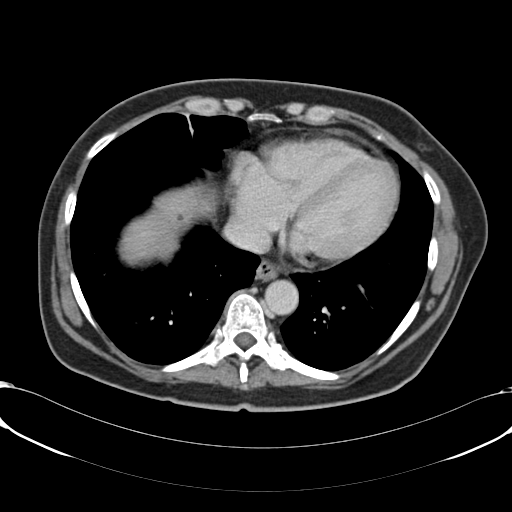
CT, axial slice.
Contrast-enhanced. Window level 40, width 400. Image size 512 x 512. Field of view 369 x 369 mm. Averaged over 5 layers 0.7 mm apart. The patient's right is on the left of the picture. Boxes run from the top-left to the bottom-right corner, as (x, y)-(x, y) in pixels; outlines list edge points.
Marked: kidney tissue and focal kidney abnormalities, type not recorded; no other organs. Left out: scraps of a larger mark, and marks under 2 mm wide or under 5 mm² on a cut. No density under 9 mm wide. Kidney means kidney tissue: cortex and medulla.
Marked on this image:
This slice is about 7 cm above the level of the kidneys and shows no kidney.